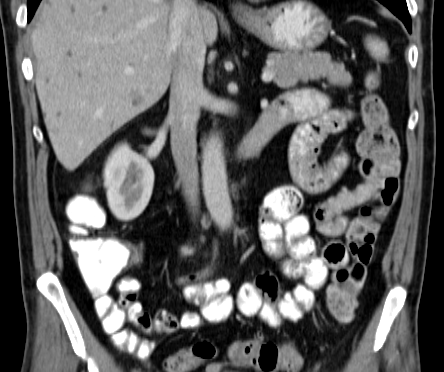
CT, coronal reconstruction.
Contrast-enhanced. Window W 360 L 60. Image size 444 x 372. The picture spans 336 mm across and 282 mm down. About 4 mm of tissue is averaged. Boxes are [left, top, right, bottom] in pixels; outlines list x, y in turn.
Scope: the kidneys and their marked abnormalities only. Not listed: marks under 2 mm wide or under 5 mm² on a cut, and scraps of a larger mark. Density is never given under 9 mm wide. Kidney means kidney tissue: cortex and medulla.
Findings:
Right kidney tissue: [101, 141, 157, 224]. The left kidney is not seen on this cut.
No abnormality is recorded in the right kidney on this cut.